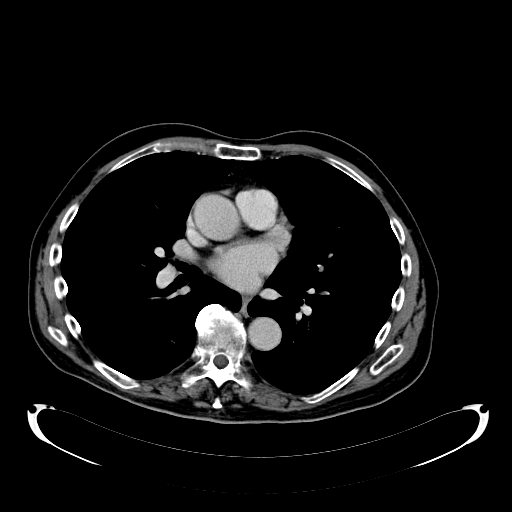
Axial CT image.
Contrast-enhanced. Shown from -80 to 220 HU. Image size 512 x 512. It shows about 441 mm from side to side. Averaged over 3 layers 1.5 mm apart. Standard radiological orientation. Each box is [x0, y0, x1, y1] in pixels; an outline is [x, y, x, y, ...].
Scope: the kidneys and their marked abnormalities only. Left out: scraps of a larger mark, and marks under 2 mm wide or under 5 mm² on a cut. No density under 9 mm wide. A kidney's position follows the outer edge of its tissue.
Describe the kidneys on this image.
The slice lies above the level of the kidneys, by about 11 cm; no kidney tissue is cut.